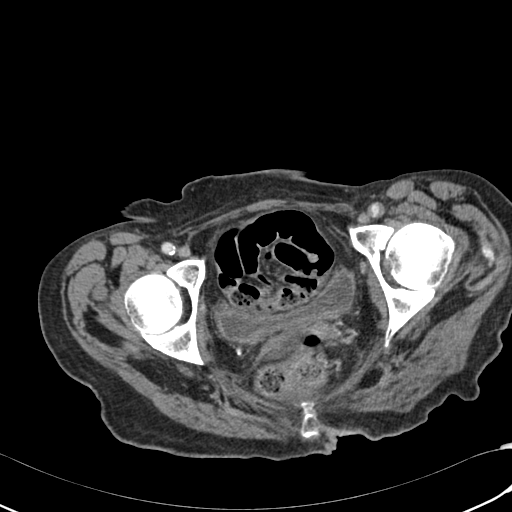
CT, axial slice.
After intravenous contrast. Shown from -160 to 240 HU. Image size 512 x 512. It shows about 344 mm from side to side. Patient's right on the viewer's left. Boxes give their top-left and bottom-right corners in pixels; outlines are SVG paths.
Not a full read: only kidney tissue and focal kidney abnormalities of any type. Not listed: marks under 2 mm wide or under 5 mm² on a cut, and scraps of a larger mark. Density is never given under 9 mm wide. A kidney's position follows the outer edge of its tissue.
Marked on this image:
No kidney is on this slice, which lies about 16 cm below the level of the kidneys.